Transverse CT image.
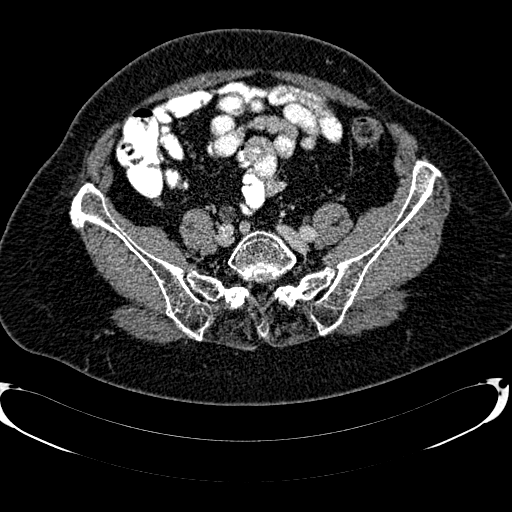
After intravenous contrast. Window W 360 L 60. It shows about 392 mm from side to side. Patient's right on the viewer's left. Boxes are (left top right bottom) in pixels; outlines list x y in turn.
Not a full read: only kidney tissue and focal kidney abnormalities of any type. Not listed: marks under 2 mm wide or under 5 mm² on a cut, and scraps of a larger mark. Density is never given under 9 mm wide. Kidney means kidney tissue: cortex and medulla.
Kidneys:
This slice is about 6 cm below the level of the kidneys and shows no kidney.